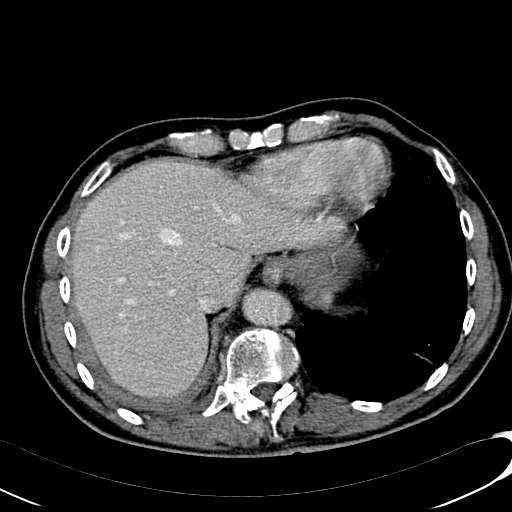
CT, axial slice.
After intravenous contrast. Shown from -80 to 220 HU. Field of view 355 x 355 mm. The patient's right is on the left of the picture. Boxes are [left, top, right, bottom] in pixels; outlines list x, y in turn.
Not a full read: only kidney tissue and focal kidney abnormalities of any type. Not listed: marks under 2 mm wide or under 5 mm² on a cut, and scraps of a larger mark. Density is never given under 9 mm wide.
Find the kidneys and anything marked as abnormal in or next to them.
No kidney is on this slice, which lies about 3 cm above the level of the kidneys.